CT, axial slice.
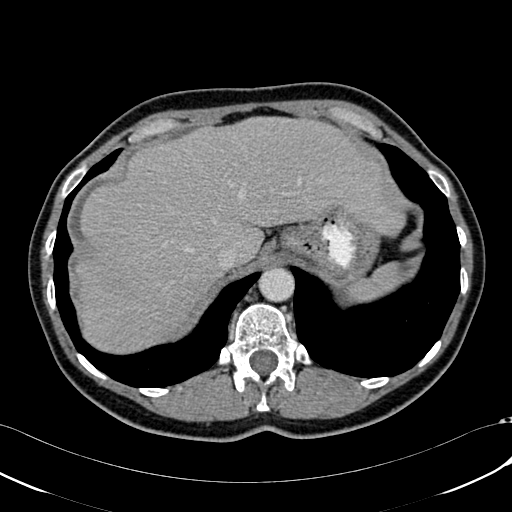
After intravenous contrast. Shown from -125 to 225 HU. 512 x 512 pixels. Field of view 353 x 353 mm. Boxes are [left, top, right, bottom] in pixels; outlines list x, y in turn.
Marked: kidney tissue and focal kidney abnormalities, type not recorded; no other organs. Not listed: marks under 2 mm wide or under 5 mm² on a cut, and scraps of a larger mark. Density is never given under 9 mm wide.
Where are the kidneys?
The slice lies above the level of the kidneys, by less than 3 cm; no kidney tissue is cut.
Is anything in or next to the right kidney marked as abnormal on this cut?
No.
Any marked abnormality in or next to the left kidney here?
No.